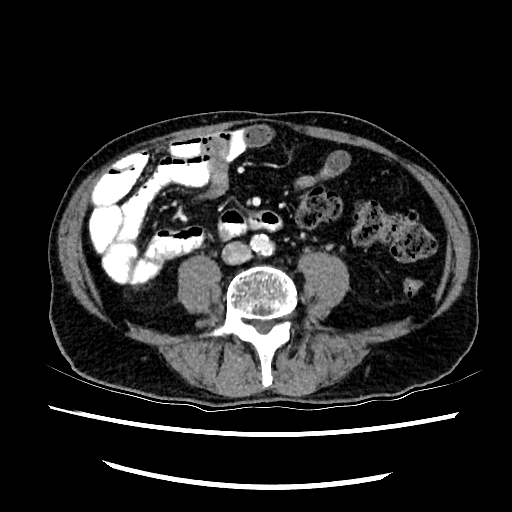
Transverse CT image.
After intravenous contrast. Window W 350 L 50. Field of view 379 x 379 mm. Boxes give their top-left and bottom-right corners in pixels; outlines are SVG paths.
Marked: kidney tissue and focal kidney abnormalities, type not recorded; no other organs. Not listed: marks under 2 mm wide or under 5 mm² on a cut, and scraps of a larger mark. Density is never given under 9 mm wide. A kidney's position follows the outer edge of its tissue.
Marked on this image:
The slice lies below the level of the kidneys, by about 3 cm; no kidney tissue is cut.